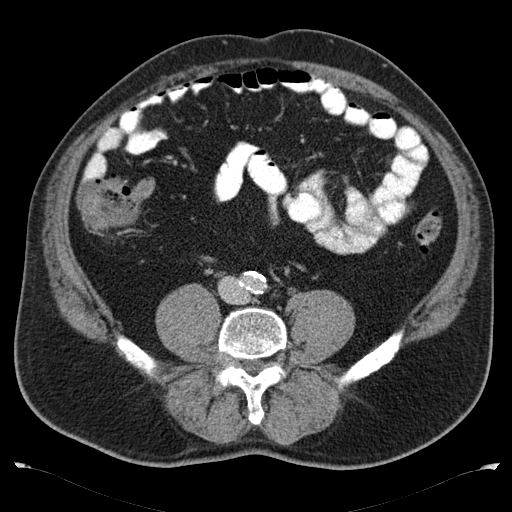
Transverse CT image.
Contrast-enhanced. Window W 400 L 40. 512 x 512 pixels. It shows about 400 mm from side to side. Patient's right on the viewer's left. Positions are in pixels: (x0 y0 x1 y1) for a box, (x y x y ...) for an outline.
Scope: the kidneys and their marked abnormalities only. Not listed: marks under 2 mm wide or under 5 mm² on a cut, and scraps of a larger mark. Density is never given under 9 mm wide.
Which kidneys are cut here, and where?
The slice lies below the level of the kidneys, by roughly 3 cm; no kidney tissue is cut.
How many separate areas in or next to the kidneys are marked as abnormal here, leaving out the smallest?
None.